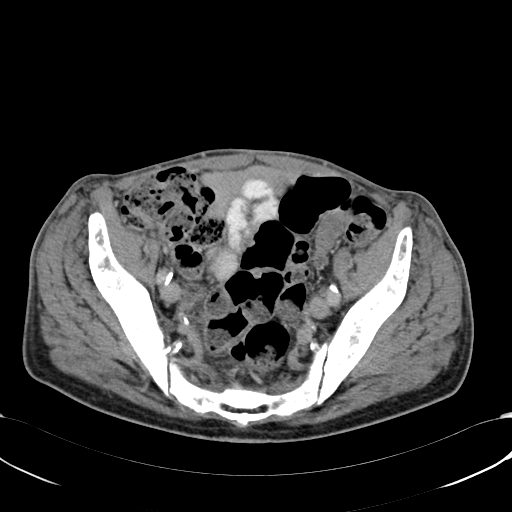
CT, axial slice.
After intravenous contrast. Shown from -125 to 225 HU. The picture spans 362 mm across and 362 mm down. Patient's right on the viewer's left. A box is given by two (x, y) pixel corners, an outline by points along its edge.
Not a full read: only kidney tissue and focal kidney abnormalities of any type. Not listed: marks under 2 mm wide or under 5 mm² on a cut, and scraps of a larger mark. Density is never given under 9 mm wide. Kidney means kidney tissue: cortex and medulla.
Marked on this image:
The slice lies below the level of the kidneys, by about 10 cm; no kidney tissue is cut.